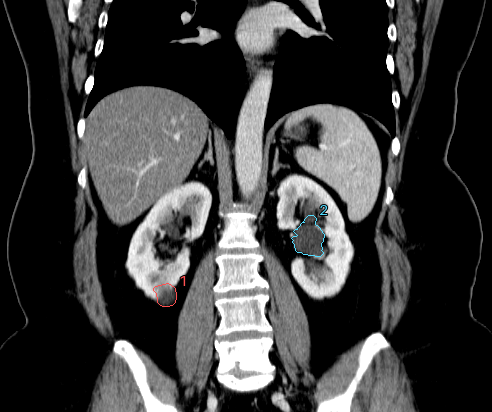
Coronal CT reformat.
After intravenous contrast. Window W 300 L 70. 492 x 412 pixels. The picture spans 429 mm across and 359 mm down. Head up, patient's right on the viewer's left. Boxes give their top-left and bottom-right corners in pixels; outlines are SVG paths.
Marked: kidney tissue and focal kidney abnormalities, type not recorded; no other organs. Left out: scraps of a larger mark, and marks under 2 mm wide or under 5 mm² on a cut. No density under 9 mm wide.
Right kidney tissue: outline M191 182H199L203 184L211 194V207L208 213L205 229L201 236L197 239H192L190 231L191 218L189 215H186L180 211L175 212L173 214L172 222L160 228L152 242L155 256L159 258L163 264H166L172 261L184 248H187L189 250V266L187 271L175 287L167 285L156 288L155 289L159 297L154 299L146 294L136 284L129 273L127 262L130 243L137 228L142 223L158 200L168 192Z. Left kidney tissue: outline M292 174H299L302 176L309 177L319 184L330 195L337 205L344 219L345 231L353 247V258L344 284L335 295L324 298H314L307 294L292 274L291 265L292 262L297 258L304 261L308 270L311 267H324L326 265V258L331 250L329 239L325 232V219L323 212L318 208H307V201L304 199H300L296 206L294 215L295 227L293 229L284 230L279 228L277 222V205L280 200L278 189L281 183Z.
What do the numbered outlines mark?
1. 20 x 18 mm abnormality of the right kidney, lower pole, average density 25 HU, hypodense to the adjacent parenchyma (135 HU).
2. Marked area at the sinus of the left kidney, lesion or part of the collecting system, not told apart; mean about 10 HU, close to water in density.
Marked but not outlined on the picture:
7 x 4 mm abnormality of the right kidney, lower pole, at x1=150 y1=276 x2=158 y2=285.